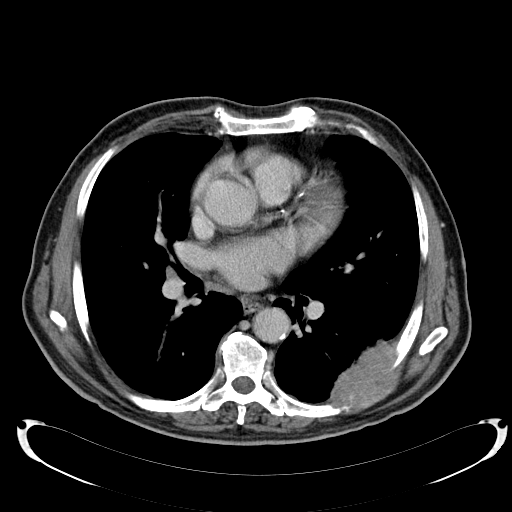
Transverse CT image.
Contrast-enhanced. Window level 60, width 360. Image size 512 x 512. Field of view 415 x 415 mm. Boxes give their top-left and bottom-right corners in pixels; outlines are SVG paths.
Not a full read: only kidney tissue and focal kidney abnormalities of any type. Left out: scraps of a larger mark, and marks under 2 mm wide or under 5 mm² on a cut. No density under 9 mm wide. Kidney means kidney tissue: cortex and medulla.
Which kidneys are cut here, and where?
No kidney is on this slice, which lies roughly 16 cm above the level of the kidneys.
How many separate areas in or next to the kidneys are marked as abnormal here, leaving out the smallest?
None.